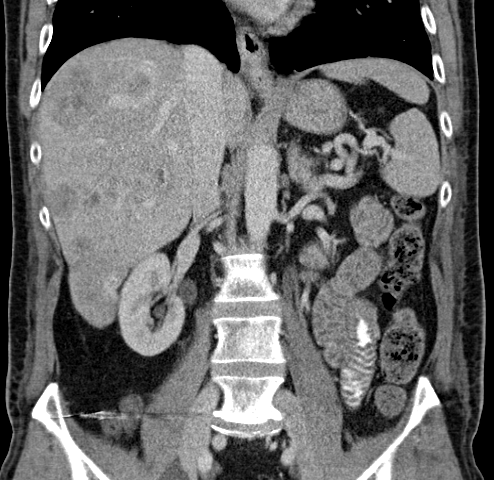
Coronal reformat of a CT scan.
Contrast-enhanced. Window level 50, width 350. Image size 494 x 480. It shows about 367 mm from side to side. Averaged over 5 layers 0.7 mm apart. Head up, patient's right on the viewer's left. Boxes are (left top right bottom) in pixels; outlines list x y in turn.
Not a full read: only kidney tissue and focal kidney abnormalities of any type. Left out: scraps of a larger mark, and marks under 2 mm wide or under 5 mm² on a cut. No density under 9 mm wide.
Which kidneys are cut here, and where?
The right renal parenchyma is at (117 252 187 359). No left kidney on this image.
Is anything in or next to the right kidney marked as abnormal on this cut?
No. No abnormality is recorded in the right kidney on this cut.
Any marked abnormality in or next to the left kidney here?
No.